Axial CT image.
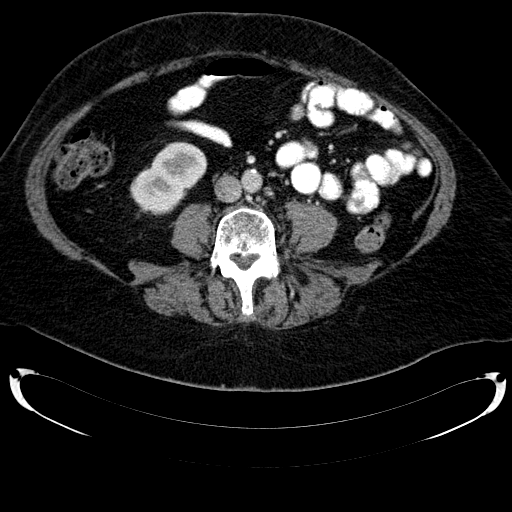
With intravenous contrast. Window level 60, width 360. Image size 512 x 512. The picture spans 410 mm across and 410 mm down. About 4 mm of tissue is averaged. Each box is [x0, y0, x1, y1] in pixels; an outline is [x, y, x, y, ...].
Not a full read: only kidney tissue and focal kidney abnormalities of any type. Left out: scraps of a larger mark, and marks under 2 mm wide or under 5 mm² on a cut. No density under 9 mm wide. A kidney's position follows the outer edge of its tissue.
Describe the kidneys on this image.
Right kidney tissue: outline [174, 143, 190, 144, 201, 150, 205, 155, 207, 161, 207, 169, 192, 186, 186, 187, 184, 189, 178, 204, 174, 207, 167, 211, 141, 211, 143, 210, 141, 208, 145, 208, 141, 207, 136, 202, 132, 193, 132, 185, 136, 177, 140, 173, 152, 169, 153, 163, 160, 152, 168, 144]. The left kidney is not seen on this cut.
No focal lesion is recorded in the right kidney on this cut.